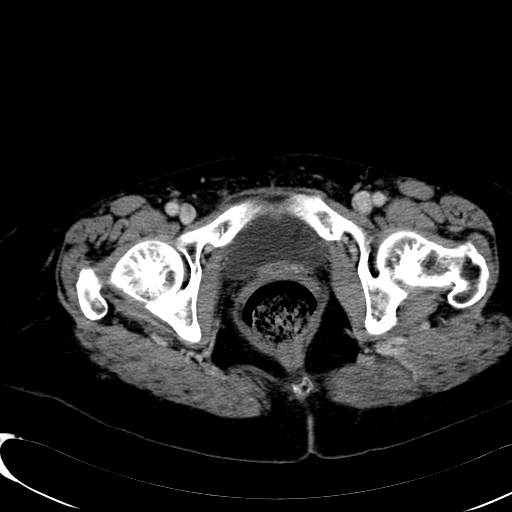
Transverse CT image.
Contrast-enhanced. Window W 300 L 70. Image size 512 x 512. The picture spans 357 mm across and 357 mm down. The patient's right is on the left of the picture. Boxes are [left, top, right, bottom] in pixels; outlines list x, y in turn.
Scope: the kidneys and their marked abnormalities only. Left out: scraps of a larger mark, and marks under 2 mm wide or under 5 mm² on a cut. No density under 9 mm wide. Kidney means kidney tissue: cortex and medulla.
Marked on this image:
The slice lies below the level of the kidneys, by roughly 18 cm; no kidney tissue is cut.